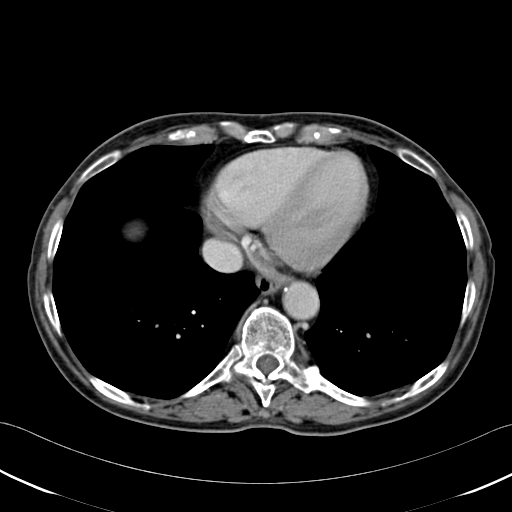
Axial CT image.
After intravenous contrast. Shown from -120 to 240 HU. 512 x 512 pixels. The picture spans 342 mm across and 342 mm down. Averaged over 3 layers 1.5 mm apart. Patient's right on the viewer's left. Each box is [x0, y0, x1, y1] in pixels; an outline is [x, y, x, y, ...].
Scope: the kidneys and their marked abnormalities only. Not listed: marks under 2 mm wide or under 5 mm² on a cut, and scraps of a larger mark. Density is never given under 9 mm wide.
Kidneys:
This slice is about 7 cm above the level of the kidneys and shows no kidney.